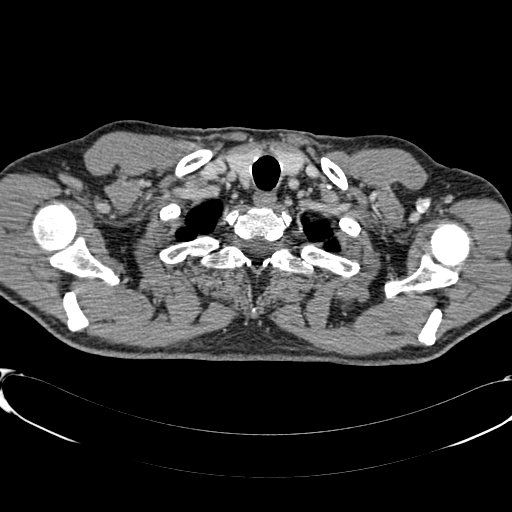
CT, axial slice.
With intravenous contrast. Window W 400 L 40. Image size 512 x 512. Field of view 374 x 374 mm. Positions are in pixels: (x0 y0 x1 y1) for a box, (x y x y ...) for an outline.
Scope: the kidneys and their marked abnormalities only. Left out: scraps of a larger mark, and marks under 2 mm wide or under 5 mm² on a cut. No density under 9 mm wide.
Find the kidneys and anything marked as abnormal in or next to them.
No kidney is on this slice, which lies about 26 cm above the level of the kidneys.